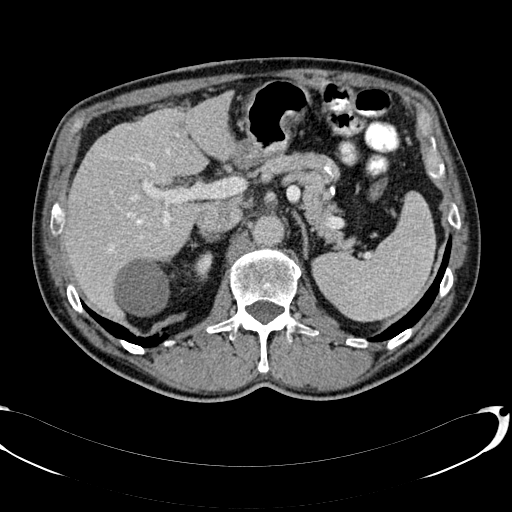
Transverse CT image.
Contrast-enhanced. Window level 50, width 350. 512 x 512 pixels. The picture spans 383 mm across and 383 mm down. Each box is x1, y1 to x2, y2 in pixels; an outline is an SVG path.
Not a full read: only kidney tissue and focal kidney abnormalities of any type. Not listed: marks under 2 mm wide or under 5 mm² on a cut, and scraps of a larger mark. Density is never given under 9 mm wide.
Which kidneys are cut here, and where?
Right kidney tissue: outline M207 253L211 254V266L210 269L206 272L205 277H198L194 271L193 273L188 274V271L193 269L194 263L202 255Z; the slice crosses its upper third. No left kidney on this image.
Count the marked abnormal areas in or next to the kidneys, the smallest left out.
One.
- The right kidney has an abnormality of 46 mm, outline M137 258H143L144 260L150 261L158 260L159 268L168 278L169 295L165 307L154 314L146 316H138L128 311L120 310L114 300V280L118 272L122 267L126 266L129 262Z; separate from the kidney tissue on this cut, joined to it elsewhere; about 35 HU inside.